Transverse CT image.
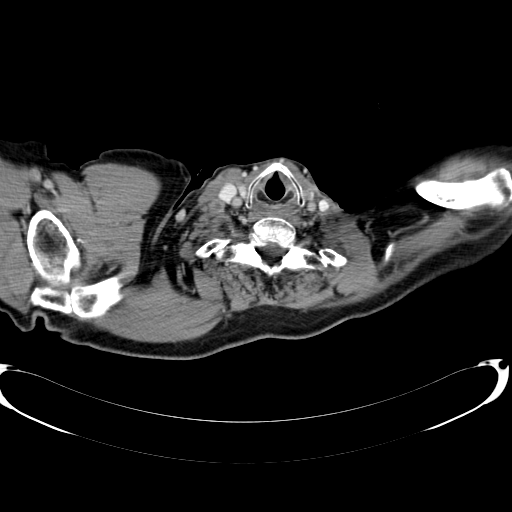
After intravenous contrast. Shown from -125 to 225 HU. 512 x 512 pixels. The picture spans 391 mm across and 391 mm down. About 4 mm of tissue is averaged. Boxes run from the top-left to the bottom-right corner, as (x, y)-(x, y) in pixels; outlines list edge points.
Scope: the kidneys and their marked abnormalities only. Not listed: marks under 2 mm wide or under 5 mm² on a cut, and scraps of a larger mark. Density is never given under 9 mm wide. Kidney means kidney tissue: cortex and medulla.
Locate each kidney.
The slice lies above the level of the kidneys, by about 31 cm; no kidney tissue is cut.
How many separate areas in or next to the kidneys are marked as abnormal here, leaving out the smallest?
None.